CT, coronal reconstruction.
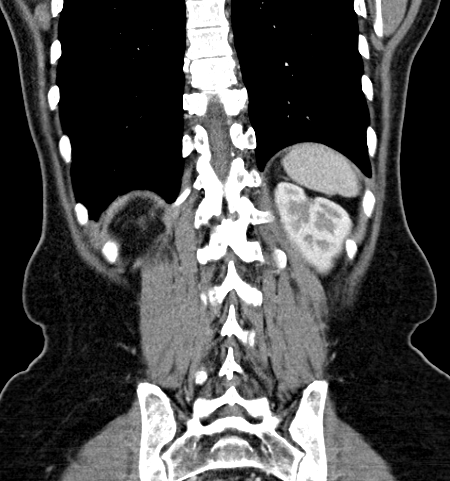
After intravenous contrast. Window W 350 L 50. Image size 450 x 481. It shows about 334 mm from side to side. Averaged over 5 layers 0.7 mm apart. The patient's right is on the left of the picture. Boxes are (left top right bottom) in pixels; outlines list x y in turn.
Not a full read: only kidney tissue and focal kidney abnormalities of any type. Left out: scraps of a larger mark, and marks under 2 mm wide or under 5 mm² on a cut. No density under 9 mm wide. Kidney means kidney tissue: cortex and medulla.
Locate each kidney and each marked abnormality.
No right kidney on this image. Left kidney tissue: outline (279 183 291 183 301 188 311 201 313 201 316 198 328 199 338 205 349 218 351 226 348 230 346 238 343 241 341 250 331 262 331 268 328 271 320 272 316 270 309 260 295 249 295 242 283 226 282 218 275 199 276 189).
The left kidney shows no marked abnormality here.